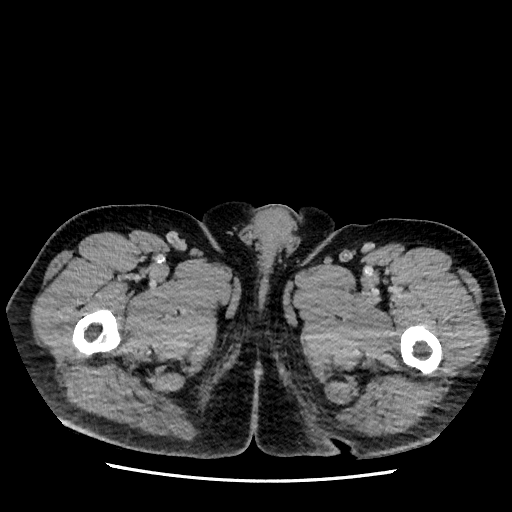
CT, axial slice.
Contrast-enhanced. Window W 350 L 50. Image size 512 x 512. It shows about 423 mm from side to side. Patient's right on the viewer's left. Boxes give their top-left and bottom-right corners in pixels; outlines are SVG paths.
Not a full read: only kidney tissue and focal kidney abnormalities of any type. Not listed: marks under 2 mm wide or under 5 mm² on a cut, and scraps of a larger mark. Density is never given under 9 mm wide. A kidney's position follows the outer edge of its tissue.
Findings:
This slice is about 23 cm below the level of the kidneys and shows no kidney.